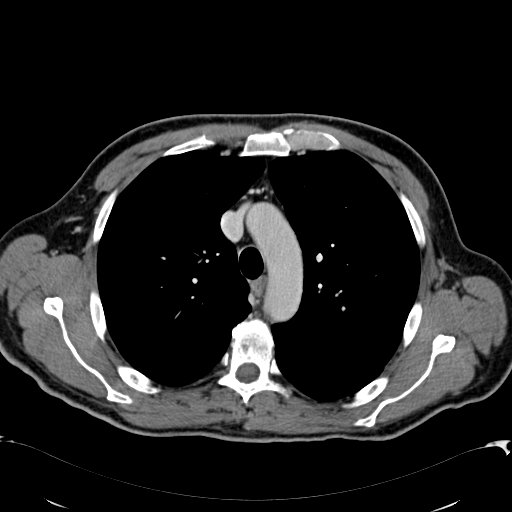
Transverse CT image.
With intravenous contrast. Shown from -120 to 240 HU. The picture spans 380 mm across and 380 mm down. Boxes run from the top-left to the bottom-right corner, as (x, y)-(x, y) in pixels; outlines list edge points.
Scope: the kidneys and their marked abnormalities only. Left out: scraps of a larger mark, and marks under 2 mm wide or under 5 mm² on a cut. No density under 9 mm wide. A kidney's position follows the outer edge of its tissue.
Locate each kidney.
This slice is about 18 cm above the level of the kidneys and shows no kidney.
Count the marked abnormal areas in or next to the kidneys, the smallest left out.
None.